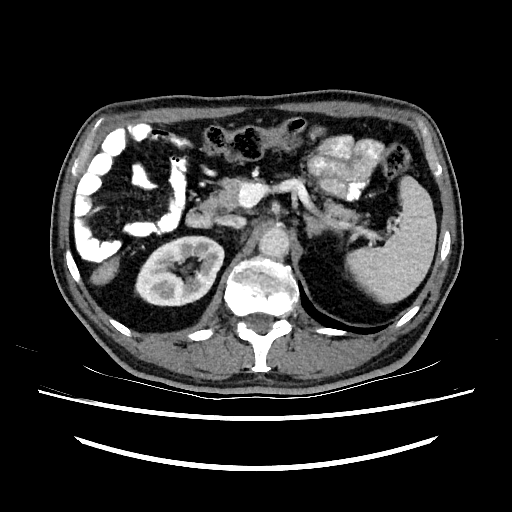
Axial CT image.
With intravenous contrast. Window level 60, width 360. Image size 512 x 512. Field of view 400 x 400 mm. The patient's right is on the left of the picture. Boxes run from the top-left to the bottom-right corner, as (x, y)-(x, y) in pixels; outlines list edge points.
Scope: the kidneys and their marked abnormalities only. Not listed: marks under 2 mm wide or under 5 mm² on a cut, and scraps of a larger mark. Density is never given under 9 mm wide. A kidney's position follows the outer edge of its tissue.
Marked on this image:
Right kidney tissue: outline (190, 236) (204, 236) (210, 238) (220, 244) (225, 252) (222, 267) (217, 272) (216, 280) (211, 288) (203, 297) (195, 300) (194, 302) (178, 307) (161, 307) (143, 300) (137, 293) (137, 278) (145, 262) (156, 250) (166, 243) (178, 238). This cut lies at the very end of the left kidney.
No focal abnormality is recorded in the right kidney on this cut.